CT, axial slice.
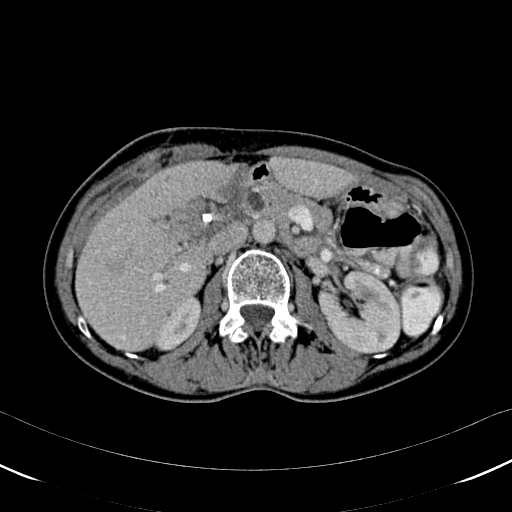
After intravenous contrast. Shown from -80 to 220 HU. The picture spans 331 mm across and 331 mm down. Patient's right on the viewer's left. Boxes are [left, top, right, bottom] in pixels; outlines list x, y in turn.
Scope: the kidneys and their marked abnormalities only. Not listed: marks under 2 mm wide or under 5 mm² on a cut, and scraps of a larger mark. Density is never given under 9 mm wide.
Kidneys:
Right kidney [154, 295, 202, 352], at the level of its upper third. Left kidney tissue: [316, 270, 402, 355], cut through its middle third.
No focal abnormality is recorded in either kidney on this cut.